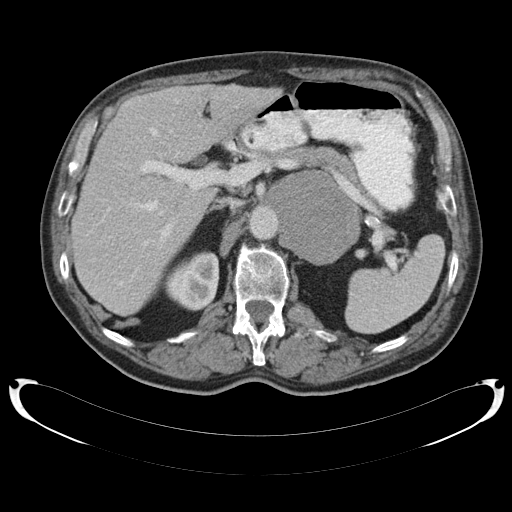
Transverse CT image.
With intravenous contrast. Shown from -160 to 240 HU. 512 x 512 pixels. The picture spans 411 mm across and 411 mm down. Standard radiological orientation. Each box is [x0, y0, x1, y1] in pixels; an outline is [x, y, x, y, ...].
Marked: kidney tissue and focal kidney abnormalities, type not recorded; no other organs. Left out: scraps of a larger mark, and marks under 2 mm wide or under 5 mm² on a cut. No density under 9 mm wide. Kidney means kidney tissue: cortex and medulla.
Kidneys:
Right kidney tissue: outline [202, 253, 213, 253, 218, 258, 218, 287, 216, 290, 216, 295, 211, 303, 200, 310, 190, 310, 182, 306, 180, 303, 167, 294, 166, 282, 173, 270, 183, 265, 193, 257]. This cut lies at the very end of the left kidney.
No focal abnormality is marked in the right kidney on this image.